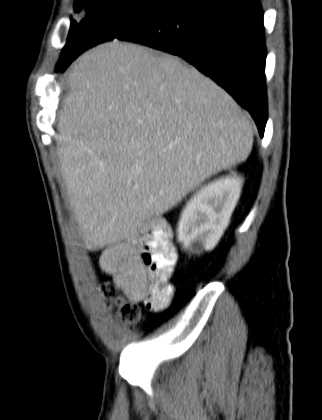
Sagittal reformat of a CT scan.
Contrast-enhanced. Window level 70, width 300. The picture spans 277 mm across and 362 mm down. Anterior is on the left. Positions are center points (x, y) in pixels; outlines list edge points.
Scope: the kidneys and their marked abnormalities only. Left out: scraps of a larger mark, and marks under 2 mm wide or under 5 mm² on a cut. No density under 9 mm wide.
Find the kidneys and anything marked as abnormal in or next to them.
Right kidney tissue: outline (232, 174) (240, 177) (242, 181) (240, 197) (237, 201) (232, 216) (218, 244) (211, 250) (203, 251) (202, 245) (198, 241) (194, 242) (192, 244) (192, 248) (195, 256) (189, 255) (188, 252) (185, 251) (178, 242) (179, 219) (182, 214) (183, 208) (200, 188) (221, 177) (225, 177).
| Finding and side | Description | Size on this cut | Attenuation | Position |
|---|---|---|---|---|
| focal abnormality, right kidney | lower pole | 12 x 10 mm | about 25 HU inside, lower than the kidney tissue beside it (about 100 HU) | center (197, 247) |